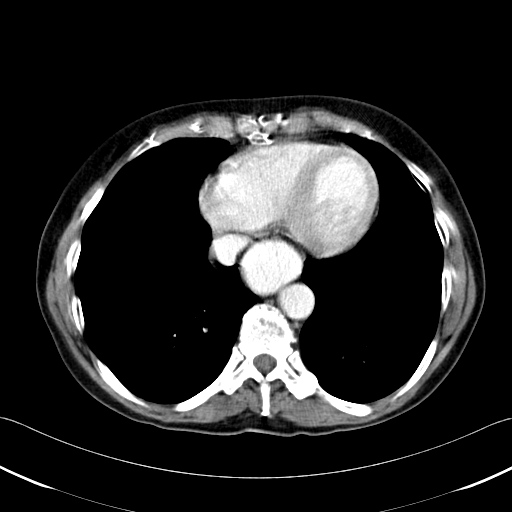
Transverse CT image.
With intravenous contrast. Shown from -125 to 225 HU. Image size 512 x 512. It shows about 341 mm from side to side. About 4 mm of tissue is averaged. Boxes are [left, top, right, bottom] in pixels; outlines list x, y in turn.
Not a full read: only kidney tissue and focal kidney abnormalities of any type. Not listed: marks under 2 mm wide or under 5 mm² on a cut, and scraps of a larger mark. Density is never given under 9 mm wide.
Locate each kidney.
No kidney is on this slice, which lies roughly 5 cm above the level of the kidneys.
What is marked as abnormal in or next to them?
None.